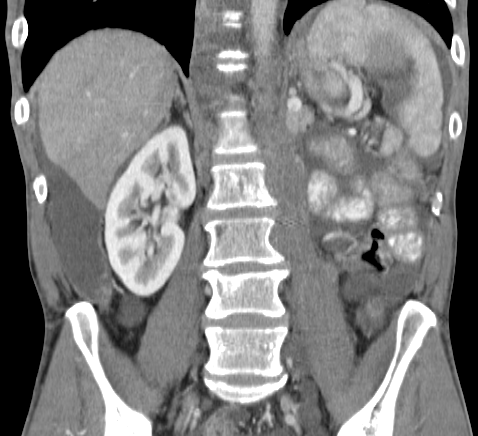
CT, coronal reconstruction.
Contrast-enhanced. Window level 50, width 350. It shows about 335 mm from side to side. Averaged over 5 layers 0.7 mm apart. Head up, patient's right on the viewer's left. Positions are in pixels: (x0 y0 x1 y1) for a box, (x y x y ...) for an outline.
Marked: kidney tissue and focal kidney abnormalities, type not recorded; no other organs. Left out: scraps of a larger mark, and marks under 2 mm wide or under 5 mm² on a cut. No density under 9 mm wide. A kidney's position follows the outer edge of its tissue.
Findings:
Right kidney tissue: outline (172 126 182 128 186 133 187 140 189 143 190 157 192 159 192 168 195 174 196 195 192 204 180 212 177 220 185 234 185 239 182 252 175 269 166 280 163 286 153 295 139 296 136 295 123 282 110 261 109 254 106 248 104 233 106 209 108 206 108 201 112 190 133 157 151 137). The left renal fossa holds no kidney.
No focal abnormality is marked in the right kidney on this image.